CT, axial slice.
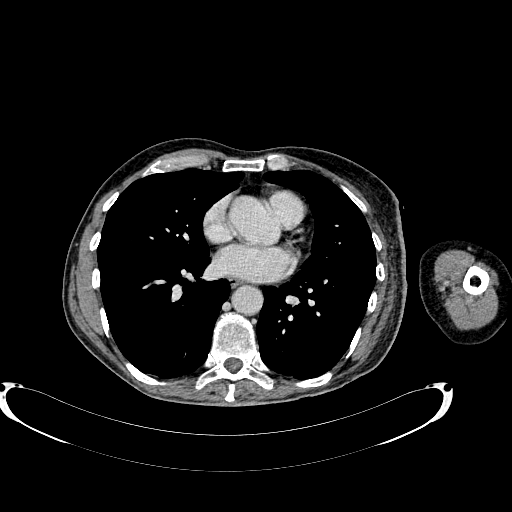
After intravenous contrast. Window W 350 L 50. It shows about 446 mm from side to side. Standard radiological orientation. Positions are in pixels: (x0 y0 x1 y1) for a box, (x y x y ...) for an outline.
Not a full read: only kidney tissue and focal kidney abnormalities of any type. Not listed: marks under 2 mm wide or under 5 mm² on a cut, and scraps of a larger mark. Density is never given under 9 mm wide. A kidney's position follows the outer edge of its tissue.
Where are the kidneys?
No kidney is on this slice, which lies about 12 cm above the level of the kidneys.
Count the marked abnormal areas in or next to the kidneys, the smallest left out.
None.